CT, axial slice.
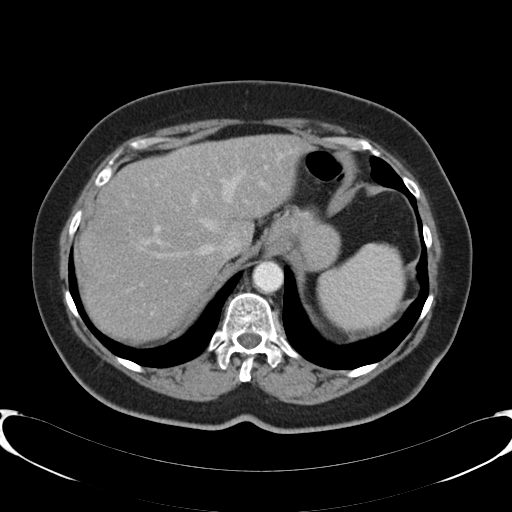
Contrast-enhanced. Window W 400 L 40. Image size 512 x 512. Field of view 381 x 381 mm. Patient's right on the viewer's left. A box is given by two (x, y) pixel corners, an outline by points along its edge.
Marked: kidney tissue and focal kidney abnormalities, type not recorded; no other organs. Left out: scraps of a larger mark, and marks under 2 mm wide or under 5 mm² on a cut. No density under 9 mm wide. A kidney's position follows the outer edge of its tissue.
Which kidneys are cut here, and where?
The slice lies above the level of the kidneys, by roughly 3 cm; no kidney tissue is cut.
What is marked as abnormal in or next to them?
None.